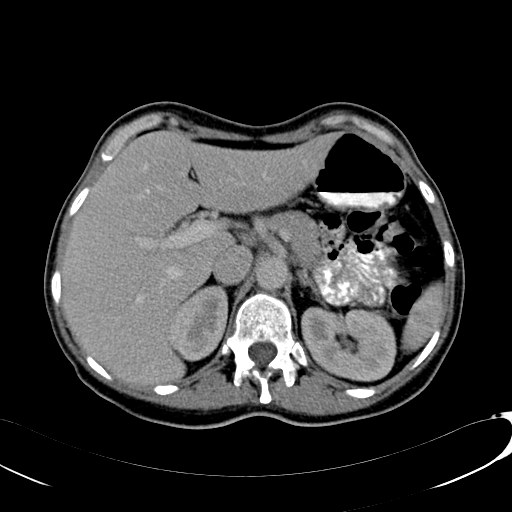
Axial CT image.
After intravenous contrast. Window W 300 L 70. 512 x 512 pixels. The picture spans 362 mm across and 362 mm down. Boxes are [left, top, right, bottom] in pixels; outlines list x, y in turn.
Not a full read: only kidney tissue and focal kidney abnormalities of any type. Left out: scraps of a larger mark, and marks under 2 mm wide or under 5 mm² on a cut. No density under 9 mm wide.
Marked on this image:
The right renal parenchyma is at [169, 284, 231, 363], cut through its upper pole. Left kidney tissue: [299, 305, 398, 384].
No focal lesion is recorded in either kidney on this cut.